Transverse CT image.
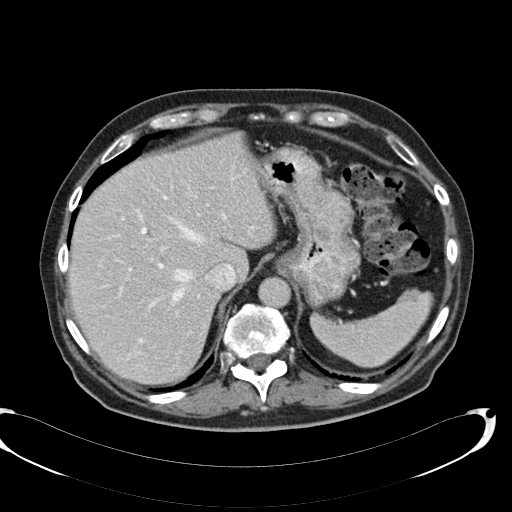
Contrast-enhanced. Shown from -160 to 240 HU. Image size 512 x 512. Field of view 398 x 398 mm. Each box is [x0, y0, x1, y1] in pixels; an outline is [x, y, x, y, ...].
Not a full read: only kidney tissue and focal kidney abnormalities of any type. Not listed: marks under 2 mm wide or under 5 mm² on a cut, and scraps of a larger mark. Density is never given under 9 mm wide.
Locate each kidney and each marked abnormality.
No kidney is on this slice, which lies roughly 4 cm above the level of the kidneys.